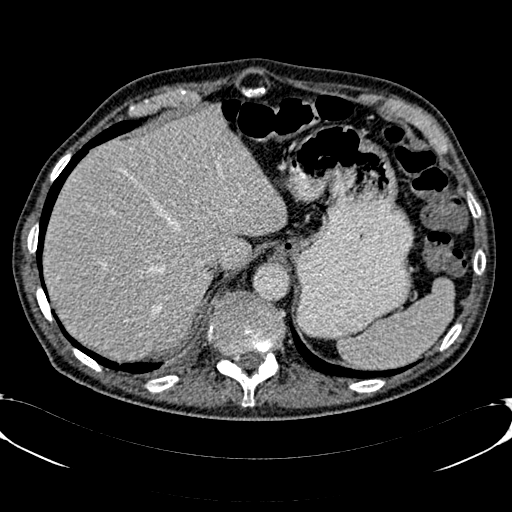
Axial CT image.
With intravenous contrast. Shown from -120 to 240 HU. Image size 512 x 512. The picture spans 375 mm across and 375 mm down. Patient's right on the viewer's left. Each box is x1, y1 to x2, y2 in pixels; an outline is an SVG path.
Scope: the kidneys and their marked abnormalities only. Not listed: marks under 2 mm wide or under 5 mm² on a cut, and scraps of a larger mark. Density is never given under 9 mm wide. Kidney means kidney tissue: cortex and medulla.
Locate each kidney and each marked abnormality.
This slice is roughly 3 cm above the level of the kidneys and shows no kidney.